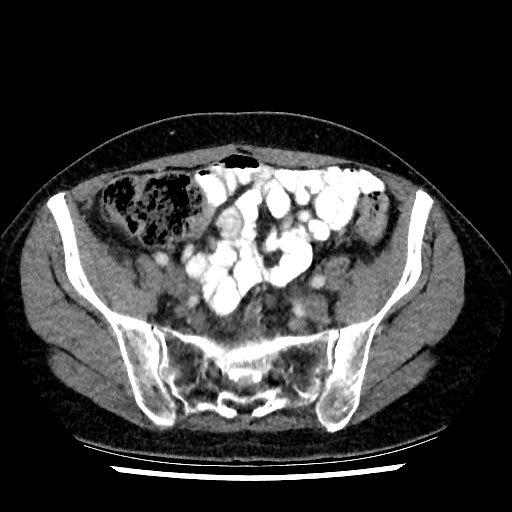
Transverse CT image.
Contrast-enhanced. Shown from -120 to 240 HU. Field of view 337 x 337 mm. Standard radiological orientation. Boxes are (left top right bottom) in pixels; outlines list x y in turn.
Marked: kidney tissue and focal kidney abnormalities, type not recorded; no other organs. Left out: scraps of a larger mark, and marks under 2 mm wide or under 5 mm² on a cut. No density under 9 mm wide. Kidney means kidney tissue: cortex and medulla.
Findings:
This slice is roughly 9 cm below the level of the kidneys and shows no kidney.